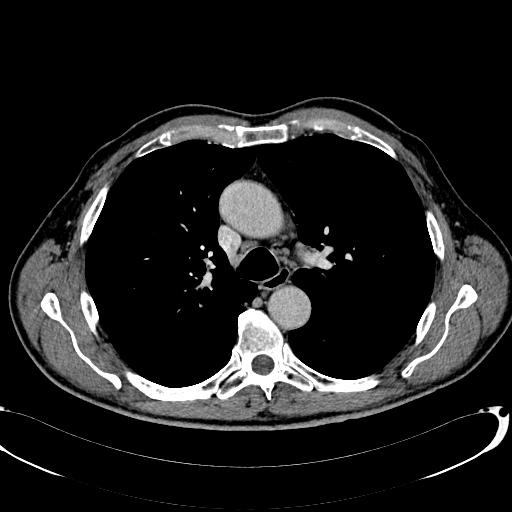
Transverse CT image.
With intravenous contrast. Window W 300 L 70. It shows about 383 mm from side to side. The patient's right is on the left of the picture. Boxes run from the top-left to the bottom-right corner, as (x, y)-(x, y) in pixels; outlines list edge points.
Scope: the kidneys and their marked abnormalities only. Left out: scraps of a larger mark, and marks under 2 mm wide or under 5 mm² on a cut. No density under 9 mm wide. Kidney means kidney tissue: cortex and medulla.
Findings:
No kidney is on this slice, which lies about 20 cm above the level of the kidneys.